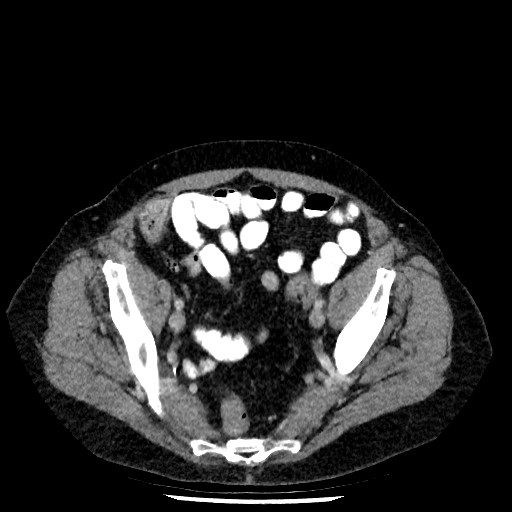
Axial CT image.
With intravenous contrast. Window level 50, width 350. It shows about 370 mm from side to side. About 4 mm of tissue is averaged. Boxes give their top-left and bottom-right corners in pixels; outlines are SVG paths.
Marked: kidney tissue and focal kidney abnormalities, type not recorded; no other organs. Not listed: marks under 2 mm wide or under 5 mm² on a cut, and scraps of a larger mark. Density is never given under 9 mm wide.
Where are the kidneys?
The slice lies below the level of the kidneys, by roughly 9 cm; no kidney tissue is cut.
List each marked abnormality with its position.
None.